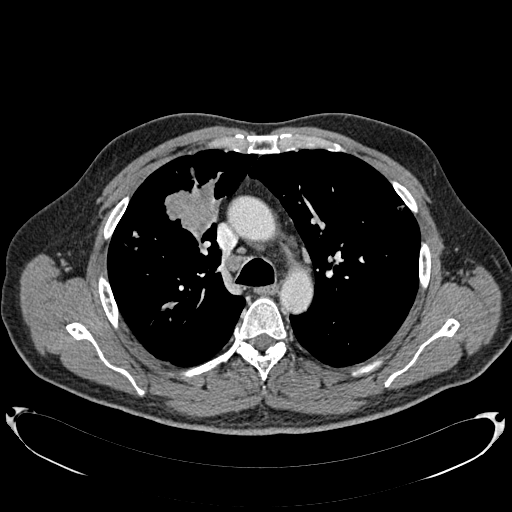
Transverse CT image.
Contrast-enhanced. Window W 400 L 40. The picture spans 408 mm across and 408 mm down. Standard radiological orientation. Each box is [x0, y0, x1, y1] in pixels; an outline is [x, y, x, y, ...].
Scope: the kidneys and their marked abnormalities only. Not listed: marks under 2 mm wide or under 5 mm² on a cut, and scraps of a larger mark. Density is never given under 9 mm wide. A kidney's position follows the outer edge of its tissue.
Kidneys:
The slice lies above the level of the kidneys, by about 21 cm; no kidney tissue is cut.